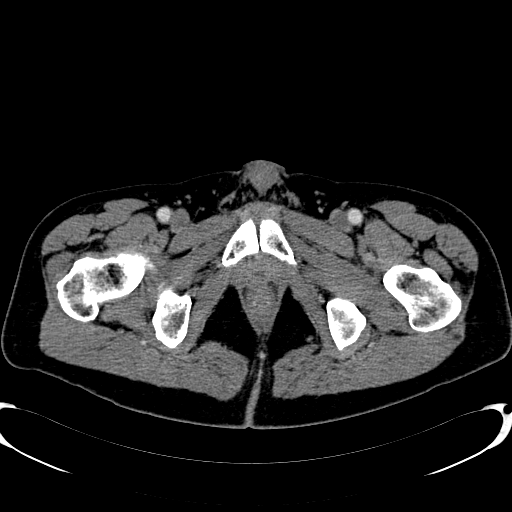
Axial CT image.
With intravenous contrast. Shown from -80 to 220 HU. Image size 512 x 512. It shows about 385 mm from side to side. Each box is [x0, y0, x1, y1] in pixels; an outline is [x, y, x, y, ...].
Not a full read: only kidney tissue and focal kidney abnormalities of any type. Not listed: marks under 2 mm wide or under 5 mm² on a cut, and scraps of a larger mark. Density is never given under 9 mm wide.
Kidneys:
The slice lies below the level of the kidneys, by roughly 19 cm; no kidney tissue is cut.